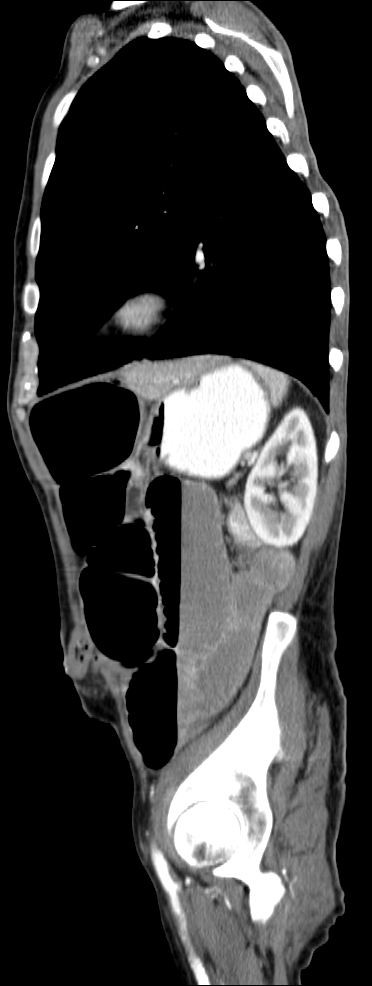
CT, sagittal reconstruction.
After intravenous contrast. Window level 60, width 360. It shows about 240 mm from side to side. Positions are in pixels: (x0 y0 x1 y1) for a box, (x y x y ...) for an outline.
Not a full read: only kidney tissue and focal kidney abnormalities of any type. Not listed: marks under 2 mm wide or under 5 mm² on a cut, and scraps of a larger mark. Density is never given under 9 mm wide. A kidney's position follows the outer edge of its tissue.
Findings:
Left kidney tissue: outline (295 409 300 409 307 417 315 439 318 457 317 490 314 499 313 512 307 528 294 545 285 548 277 547 269 543 265 543 255 532 251 526 250 520 245 509 244 494 248 478 259 455 285 418).
No focal abnormality is marked in the left kidney on this image.